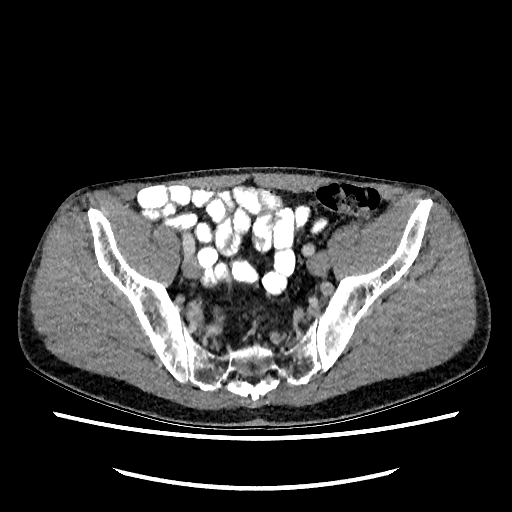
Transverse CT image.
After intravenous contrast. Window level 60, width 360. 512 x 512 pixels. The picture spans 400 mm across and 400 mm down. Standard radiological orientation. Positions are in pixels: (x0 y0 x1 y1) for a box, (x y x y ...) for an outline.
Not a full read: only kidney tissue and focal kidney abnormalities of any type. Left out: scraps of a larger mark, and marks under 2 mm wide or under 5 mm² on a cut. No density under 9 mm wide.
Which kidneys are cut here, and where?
No kidney is on this slice, which lies about 13 cm below the level of the kidneys.
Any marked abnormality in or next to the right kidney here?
No.
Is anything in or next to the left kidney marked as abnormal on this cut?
No.